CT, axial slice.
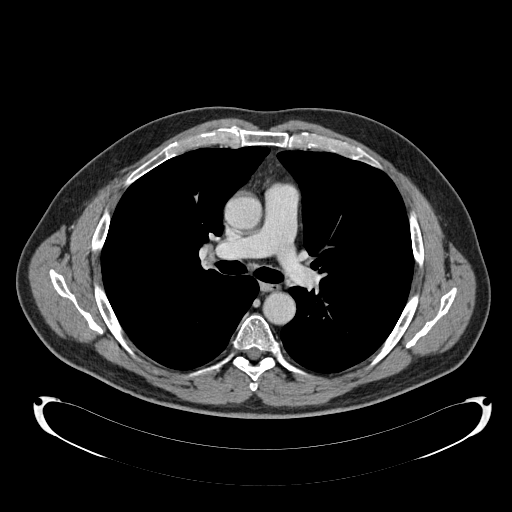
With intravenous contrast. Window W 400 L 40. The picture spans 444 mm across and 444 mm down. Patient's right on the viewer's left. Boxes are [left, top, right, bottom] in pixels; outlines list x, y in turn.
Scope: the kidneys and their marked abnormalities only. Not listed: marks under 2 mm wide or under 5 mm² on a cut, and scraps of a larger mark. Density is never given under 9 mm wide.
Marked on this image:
This slice is roughly 18 cm above the level of the kidneys and shows no kidney.